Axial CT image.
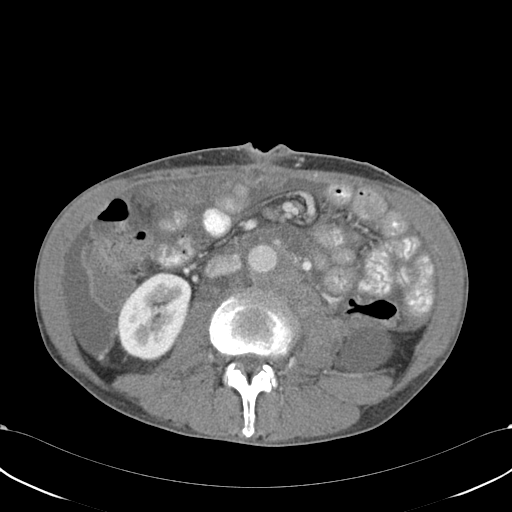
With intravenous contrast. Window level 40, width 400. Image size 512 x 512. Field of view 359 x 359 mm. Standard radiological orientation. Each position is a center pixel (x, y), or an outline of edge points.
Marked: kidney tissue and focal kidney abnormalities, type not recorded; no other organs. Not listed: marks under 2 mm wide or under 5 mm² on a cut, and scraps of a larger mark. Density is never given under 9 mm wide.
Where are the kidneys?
Right kidney tissue: outline (161, 274) (172, 274) (175, 276) (182, 277) (190, 285) (190, 301) (188, 302) (187, 314) (185, 315) (183, 327) (178, 333) (174, 344) (160, 358) (155, 359) (154, 361) (147, 361) (146, 359) (134, 357) (133, 355) (127, 353) (123, 345) (121, 344) (120, 330) (118, 329) (118, 324) (120, 323) (121, 311) (123, 310) (123, 307) (126, 304) (127, 299) (145, 281) (150, 280) (151, 278), at the level of its lower third. The left kidney is not seen on this cut.
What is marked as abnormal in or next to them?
The right kidney shows no marked focal lesion here.